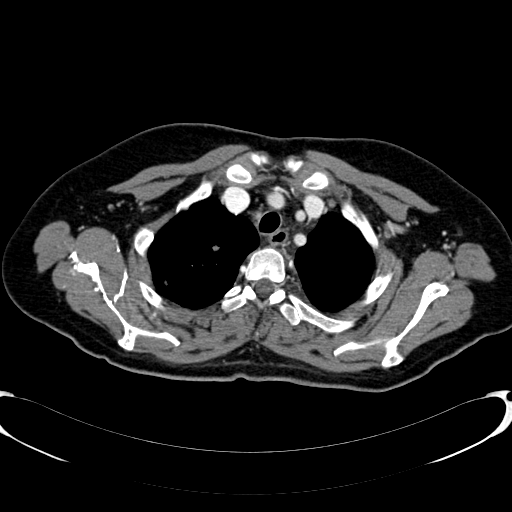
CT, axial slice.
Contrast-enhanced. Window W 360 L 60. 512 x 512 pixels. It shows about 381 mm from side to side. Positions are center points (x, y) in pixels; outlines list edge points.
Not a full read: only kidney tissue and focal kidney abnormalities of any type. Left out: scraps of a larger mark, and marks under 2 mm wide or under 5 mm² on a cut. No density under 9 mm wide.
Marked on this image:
No kidney is on this slice, which lies roughly 18 cm above the level of the kidneys.